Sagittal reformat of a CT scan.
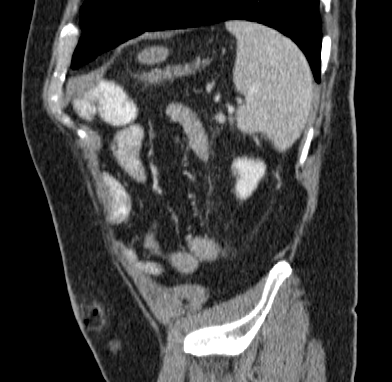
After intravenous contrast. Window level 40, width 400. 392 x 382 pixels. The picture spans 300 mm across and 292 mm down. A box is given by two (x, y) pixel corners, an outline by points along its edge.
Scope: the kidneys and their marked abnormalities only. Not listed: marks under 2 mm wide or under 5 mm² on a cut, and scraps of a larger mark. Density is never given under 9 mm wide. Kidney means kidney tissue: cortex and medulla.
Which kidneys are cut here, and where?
Left kidney (229, 153)-(268, 204).
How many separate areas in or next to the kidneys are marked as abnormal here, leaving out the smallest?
One.
Left renal focal lesion, at (231, 168)-(241, 177); seen only at its margin on this cut.